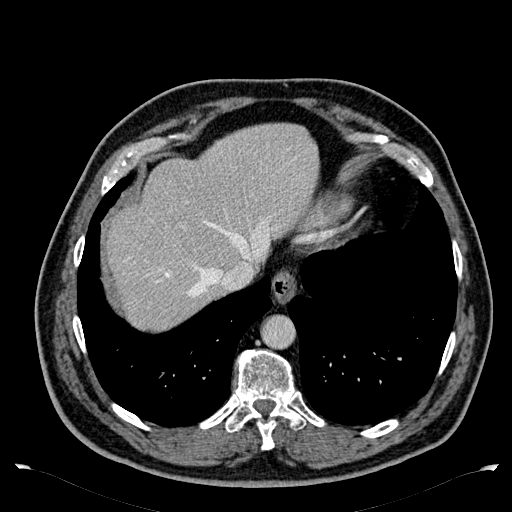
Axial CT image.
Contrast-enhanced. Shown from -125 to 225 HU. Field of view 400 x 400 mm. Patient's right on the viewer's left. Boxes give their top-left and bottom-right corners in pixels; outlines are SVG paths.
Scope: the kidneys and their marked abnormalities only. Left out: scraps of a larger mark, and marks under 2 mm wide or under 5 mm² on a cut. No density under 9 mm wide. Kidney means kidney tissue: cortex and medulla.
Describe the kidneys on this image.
No kidney is on this slice, which lies roughly 4 cm above the level of the kidneys.